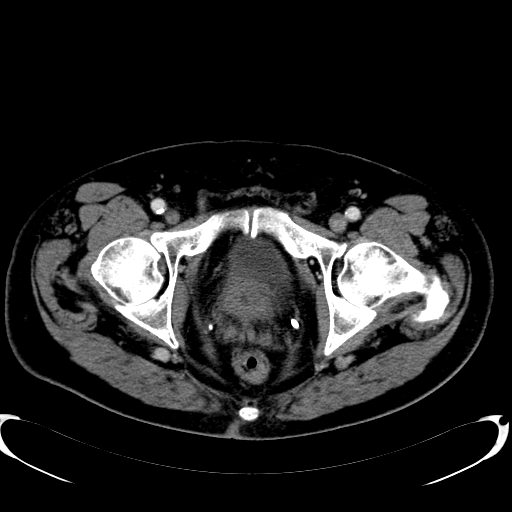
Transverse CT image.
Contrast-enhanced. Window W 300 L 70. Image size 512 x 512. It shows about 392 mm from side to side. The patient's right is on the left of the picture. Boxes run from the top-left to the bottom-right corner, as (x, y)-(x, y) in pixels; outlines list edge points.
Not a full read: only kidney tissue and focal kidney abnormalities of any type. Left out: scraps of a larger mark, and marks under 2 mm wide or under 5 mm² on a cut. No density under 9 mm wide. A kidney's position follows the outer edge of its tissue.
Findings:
The slice lies below the level of the kidneys, by roughly 15 cm; no kidney tissue is cut.